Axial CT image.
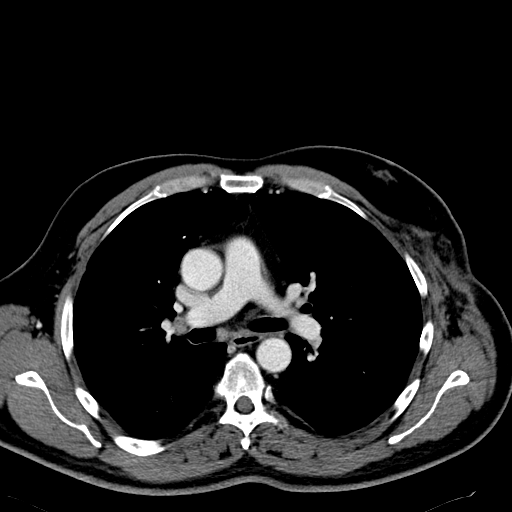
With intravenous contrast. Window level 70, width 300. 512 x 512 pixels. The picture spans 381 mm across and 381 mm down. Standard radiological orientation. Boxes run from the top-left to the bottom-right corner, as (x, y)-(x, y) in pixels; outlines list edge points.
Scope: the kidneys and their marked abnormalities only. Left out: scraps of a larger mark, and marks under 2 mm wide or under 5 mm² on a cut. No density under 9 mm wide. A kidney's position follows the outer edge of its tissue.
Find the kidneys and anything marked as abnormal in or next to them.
The slice lies above the level of the kidneys, by roughly 15 cm; no kidney tissue is cut.